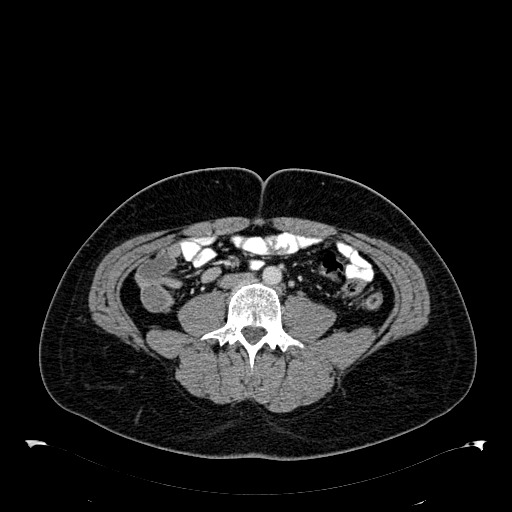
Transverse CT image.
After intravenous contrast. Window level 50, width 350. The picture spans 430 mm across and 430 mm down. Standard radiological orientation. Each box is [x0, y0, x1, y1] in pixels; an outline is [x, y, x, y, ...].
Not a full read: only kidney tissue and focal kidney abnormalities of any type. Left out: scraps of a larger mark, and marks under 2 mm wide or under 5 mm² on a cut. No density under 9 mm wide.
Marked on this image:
No kidney is on this slice, which lies about 3 cm below the level of the kidneys.